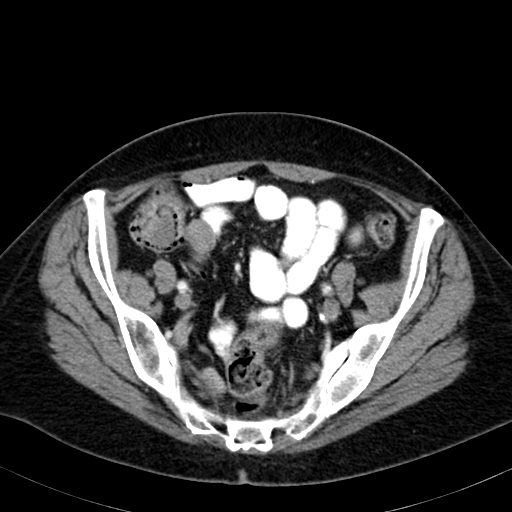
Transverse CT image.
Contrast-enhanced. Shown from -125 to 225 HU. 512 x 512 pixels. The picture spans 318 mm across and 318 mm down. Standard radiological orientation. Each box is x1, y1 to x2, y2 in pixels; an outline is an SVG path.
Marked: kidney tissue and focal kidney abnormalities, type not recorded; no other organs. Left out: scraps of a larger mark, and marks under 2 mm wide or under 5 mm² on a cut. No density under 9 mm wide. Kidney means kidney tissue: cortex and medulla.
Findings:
No kidney is on this slice, which lies roughly 12 cm below the level of the kidneys.